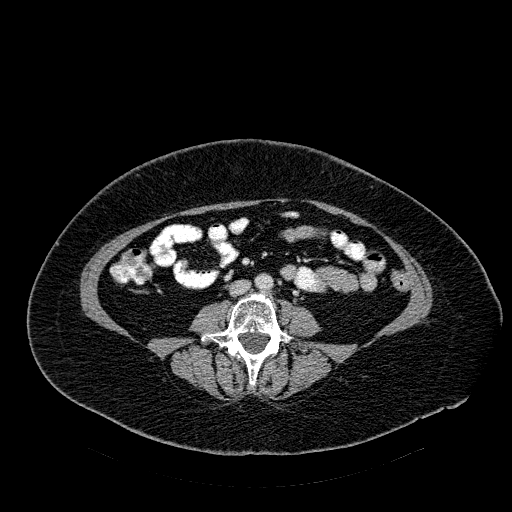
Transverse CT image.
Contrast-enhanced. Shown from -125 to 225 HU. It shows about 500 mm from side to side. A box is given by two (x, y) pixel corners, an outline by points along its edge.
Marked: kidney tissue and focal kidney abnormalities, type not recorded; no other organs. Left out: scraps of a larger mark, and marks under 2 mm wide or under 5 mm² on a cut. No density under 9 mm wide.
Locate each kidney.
The slice lies below the level of the kidneys, by less than 3 cm; no kidney tissue is cut.
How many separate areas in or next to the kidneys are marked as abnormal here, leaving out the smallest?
None.